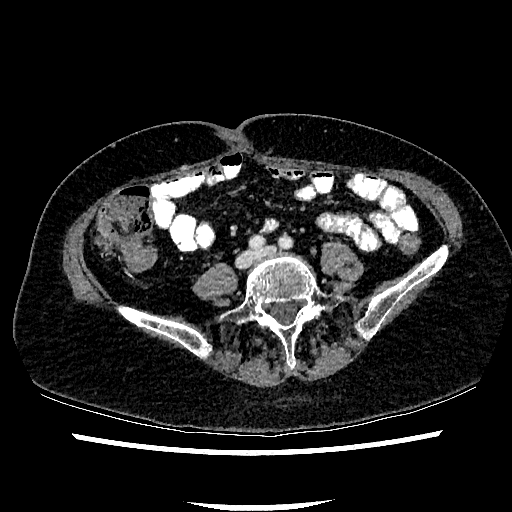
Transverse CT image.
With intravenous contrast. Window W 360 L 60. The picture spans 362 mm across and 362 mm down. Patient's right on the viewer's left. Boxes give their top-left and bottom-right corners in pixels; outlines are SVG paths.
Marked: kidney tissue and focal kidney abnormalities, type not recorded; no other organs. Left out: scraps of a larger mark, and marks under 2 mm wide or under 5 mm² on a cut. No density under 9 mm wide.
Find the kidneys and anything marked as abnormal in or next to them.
The slice lies below the level of the kidneys, by roughly 3 cm; no kidney tissue is cut.